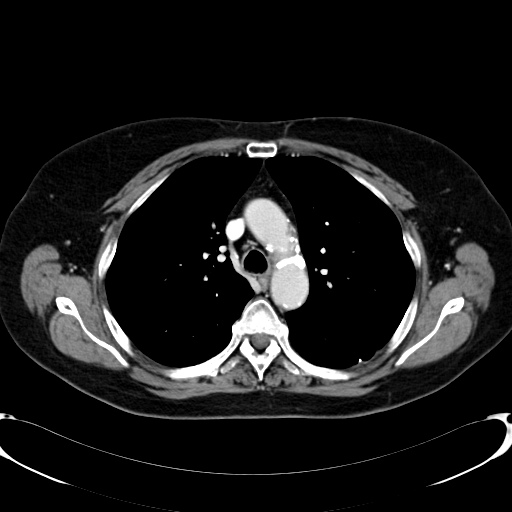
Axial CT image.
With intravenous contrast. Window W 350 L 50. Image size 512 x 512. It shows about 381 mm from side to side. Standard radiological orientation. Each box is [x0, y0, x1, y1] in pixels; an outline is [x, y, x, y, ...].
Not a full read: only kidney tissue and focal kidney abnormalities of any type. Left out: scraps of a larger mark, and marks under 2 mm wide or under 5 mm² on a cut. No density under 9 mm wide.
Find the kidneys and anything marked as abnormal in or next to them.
The slice lies above the level of the kidney, by about 18 cm; no kidney tissue is cut.